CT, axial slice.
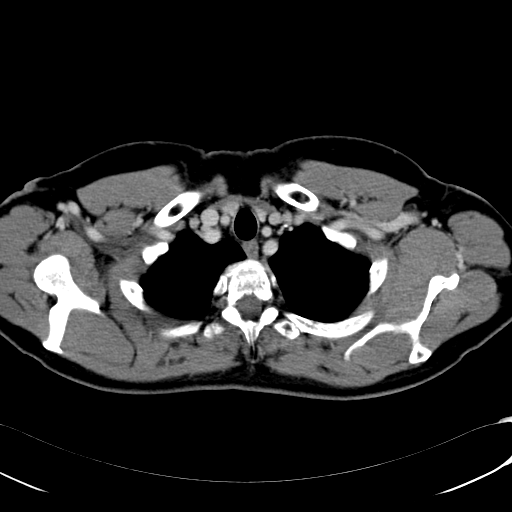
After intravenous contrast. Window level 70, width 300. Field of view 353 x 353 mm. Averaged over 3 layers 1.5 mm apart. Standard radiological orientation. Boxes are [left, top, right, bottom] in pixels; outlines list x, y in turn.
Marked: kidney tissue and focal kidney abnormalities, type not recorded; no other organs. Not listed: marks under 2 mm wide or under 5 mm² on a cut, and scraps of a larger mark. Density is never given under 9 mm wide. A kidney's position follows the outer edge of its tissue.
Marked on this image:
This slice is roughly 24 cm above the level of the kidneys and shows no kidney.